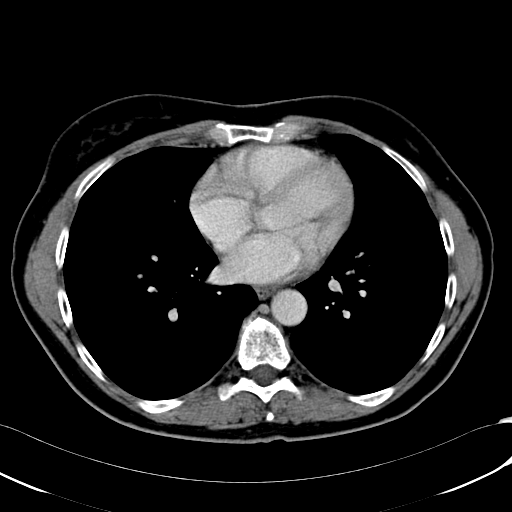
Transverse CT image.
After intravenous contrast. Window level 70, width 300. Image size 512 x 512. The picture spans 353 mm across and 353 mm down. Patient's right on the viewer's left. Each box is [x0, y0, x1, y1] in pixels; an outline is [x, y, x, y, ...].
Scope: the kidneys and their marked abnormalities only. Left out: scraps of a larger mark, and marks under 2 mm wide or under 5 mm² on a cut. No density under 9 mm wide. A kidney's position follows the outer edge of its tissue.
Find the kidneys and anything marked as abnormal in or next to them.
The slice lies above the level of the kidneys, by roughly 9 cm; no kidney tissue is cut.